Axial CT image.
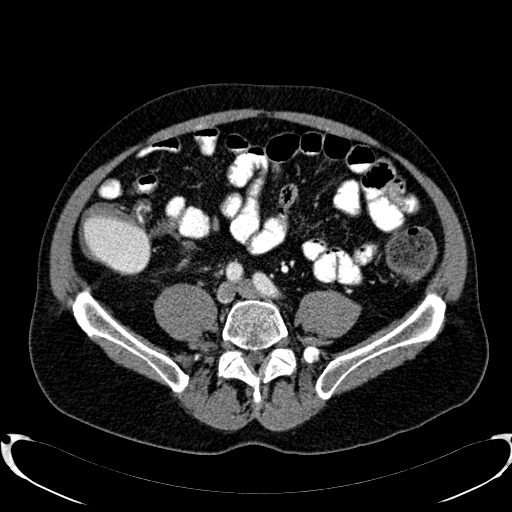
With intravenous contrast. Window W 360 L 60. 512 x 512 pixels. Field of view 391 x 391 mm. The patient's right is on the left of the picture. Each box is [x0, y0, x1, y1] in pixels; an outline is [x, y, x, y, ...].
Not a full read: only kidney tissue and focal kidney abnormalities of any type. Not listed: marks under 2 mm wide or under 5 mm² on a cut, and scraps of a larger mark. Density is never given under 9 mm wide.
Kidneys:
No kidney is on this slice, which lies about 3 cm below the level of the kidney.